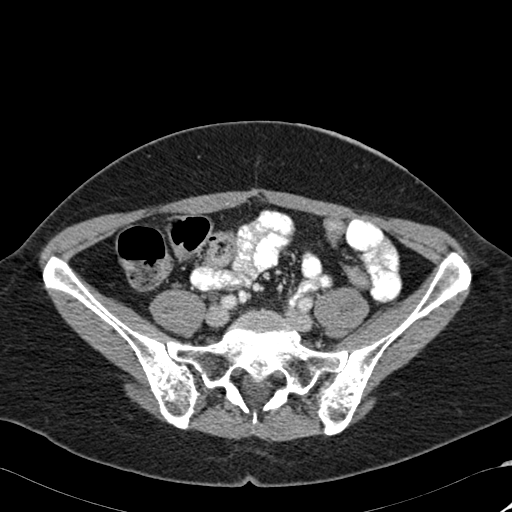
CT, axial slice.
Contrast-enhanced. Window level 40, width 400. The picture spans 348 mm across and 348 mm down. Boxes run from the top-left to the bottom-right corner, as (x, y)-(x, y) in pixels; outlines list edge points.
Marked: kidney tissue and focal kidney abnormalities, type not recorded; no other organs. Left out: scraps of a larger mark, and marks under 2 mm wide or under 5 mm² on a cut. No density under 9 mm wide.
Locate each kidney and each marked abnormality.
The slice lies below the level of the kidneys, by roughly 3 cm; no kidney tissue is cut.